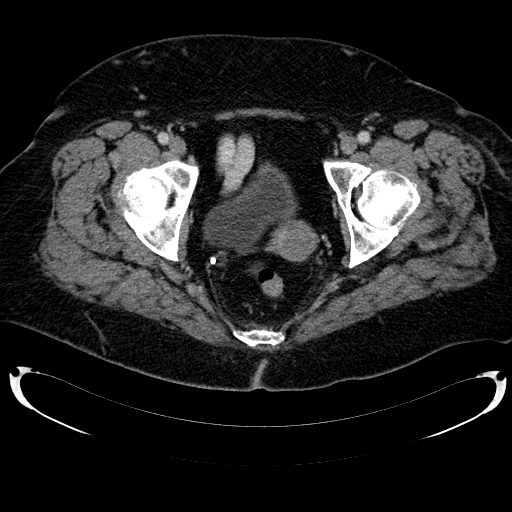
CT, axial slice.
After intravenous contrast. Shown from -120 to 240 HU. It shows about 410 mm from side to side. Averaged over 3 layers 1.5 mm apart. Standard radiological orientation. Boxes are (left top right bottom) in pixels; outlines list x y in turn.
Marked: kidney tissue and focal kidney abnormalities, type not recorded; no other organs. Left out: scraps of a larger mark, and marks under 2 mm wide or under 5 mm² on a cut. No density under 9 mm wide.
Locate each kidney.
No kidney is on this slice, which lies about 14 cm below the level of the kidney.
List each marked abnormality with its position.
None.